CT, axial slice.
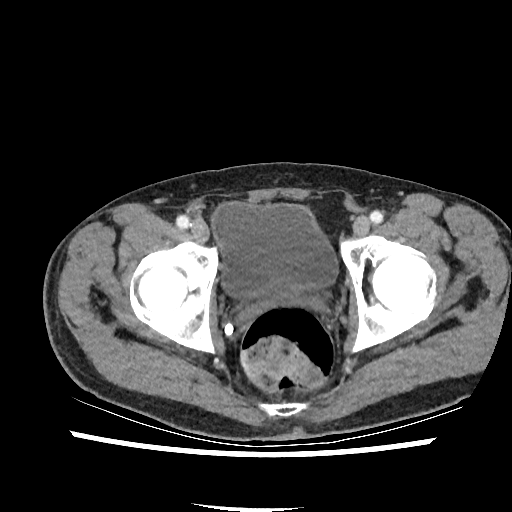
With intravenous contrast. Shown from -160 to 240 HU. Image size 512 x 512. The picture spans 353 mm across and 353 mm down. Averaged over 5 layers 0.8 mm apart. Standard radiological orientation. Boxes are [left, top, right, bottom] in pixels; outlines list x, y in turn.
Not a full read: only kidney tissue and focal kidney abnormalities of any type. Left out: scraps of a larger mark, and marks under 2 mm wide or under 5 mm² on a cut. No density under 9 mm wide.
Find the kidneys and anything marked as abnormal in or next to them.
This slice is about 17 cm below the level of the kidneys and shows no kidney.